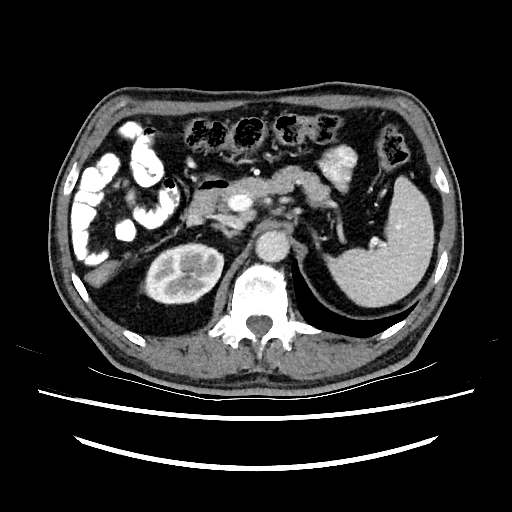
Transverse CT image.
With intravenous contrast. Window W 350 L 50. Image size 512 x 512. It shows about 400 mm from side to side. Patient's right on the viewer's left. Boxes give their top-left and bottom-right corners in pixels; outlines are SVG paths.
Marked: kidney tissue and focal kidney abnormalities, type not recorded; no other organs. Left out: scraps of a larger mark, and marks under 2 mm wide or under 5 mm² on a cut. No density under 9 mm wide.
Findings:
The right renal parenchyma is at x1=144 y1=242 x2=226 y2=305, cut through its upper pole. The left kidney is not seen on this cut.
No focal abnormality is marked in the right kidney on this image.